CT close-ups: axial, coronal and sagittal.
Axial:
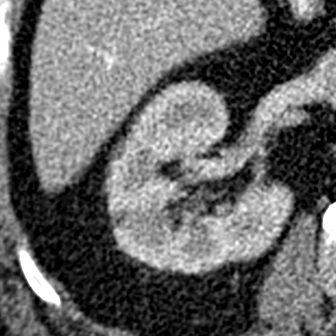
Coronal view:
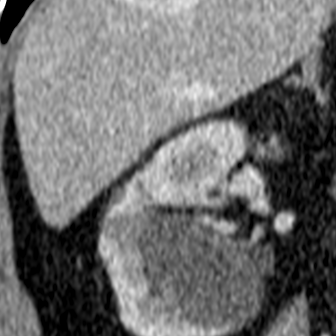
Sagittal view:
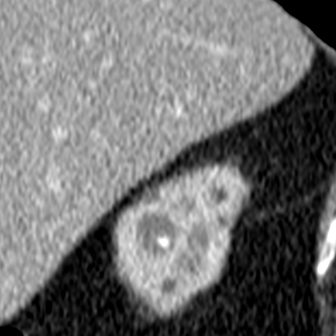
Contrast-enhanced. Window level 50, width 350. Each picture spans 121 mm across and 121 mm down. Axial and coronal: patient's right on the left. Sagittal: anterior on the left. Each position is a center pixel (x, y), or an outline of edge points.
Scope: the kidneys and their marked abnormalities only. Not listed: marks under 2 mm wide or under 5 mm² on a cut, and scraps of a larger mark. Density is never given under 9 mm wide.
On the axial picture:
Right kidney tissue: outline (175, 84) (196, 84) (207, 88) (214, 93) (222, 101) (227, 111) (227, 115) (229, 117) (229, 133) (222, 142) (209, 151) (176, 158) (164, 165) (164, 174) (170, 180) (174, 188) (172, 201) (170, 203) (170, 212) (181, 223) (186, 223) (199, 216) (228, 214) (242, 199) (256, 190) (267, 188) (269, 186) (283, 186) (290, 193) (290, 200) (292, 202) (290, 213) (277, 238) (260, 256) (239, 258) (229, 262) (219, 269) (206, 271) (204, 273) (182, 273) (180, 271) (156, 269) (151, 266) (146, 266) (142, 262) (132, 258) (120, 246) (118, 238) (114, 234) (114, 228) (121, 227) (129, 217) (129, 212) (123, 208) (117, 210) (112, 216) (109, 211) (109, 174) (111, 172) (111, 166) (116, 160) (122, 158) (127, 153) (127, 138) (129, 136) (129, 132) (146, 106) (164, 90) (167, 90), cut through its mid portion.
- The right kidney has an abnormality of 10 by 6 mm, anterolateral part, at center (118, 150).
- Abnormality of the right kidney, lateral part, 7 by 6 mm, at center (120, 217).
- Right renal abnormality, at center (180, 108); seen only at its margin on this cut.
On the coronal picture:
Right kidney tissue: outline (210, 122) (237, 123) (247, 149) (227, 174) (209, 191) (209, 198) (204, 204) (196, 206) (177, 206) (162, 217) (150, 230) (143, 234) (140, 237) (138, 244) (138, 253) (150, 269) (150, 273) (159, 278) (159, 287) (157, 290) (166, 294) (188, 317) (204, 328) (209, 326) (230, 326) (231, 330) (210, 335) (144, 335) (131, 329) (118, 312) (118, 299) (110, 280) (114, 269) (113, 262) (110, 259) (103, 258) (98, 249) (101, 230) (105, 223) (105, 215) (112, 205) (117, 205) (122, 201) (126, 194) (125, 185) (147, 164) (160, 147) (167, 145) (179, 135) (199, 125).
- Abnormality of the right kidney, lower pole, 6 by 4 mm, at center (108, 266).
- The right kidney has an abnormality of 8 by 5 mm, lateral part, at center (118, 196).
- The right kidney has an abnormality of 50 by 35 mm, medial lower pole, outline (167, 213) (203, 214) (203, 220) (206, 225) (218, 227) (232, 234) (235, 238) (234, 244) (247, 253) (251, 266) (264, 290) (261, 305) (249, 321) (242, 325) (200, 327) (174, 305) (165, 294) (158, 291) (159, 279) (150, 274) (148, 267) (138, 255) (137, 248) (140, 235) (150, 229).
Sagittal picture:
Right kidney tissue: outline (212, 167) (219, 167) (224, 170) (234, 172) (244, 186) (233, 217) (230, 218) (224, 214) (221, 214) (217, 218) (219, 224) (227, 228) (225, 253) (217, 274) (198, 294) (187, 300) (179, 302) (172, 309) (168, 309) (160, 313) (144, 313) (142, 312) (144, 299) (131, 290) (115, 258) (116, 228) (118, 223) (137, 202) (148, 205) (157, 200) (159, 198) (160, 187) (169, 180) (195, 171) (204, 171).
Abnormality of the right kidney, anterior part, 8 by 6 mm, at center (149, 196).
6 by 6 mm abnormality of the right kidney, lower pole, at center (169, 286).
Abnormality of the right kidney, posterior part, 7 by 5 mm, at center (219, 194).
5 by 5 mm abnormality of the right kidney, posterior part, at center (223, 220).
Axial center (118, 150), coronal center (118, 196) and sagittal center (149, 196) show the same abnormality: right kidney, anterolateral part, at the junction of the lower pole and mid portion, 6 mm wide, 9 mm deep and 6 mm tall on these cuts.